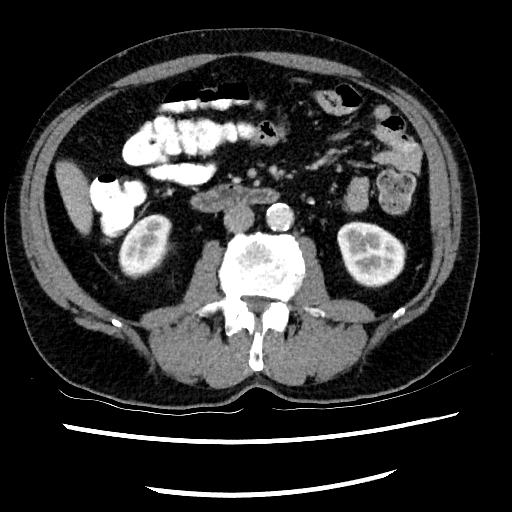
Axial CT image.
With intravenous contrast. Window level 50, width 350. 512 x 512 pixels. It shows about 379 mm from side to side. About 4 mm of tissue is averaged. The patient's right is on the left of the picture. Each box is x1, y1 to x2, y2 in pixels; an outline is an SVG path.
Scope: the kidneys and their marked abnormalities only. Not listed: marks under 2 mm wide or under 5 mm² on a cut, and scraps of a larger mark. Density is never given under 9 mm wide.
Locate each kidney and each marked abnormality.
Right kidney tissue: x1=118 y1=213 x2=174 y2=279. Left kidney x1=336 y1=220 x2=407 y2=288; the slice crosses its lower pole.
No focal abnormality is marked in either kidney on this image.